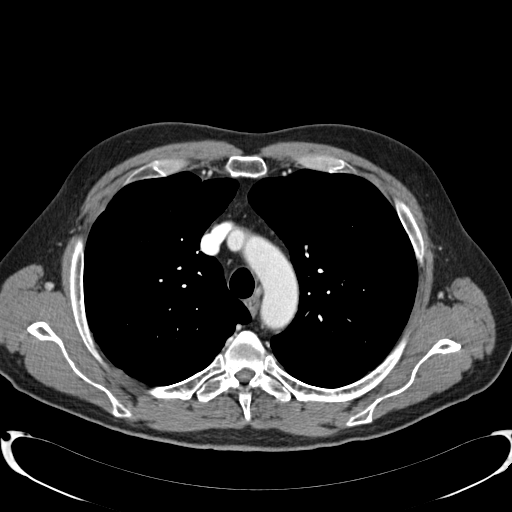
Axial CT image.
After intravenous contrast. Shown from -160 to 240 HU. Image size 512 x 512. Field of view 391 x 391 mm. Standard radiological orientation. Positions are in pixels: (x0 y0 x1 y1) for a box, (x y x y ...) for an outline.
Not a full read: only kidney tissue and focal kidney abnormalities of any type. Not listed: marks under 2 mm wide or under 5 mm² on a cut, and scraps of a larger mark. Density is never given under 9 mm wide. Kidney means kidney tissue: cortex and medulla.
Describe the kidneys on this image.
This slice is about 23 cm above the level of the kidney and shows no kidney.